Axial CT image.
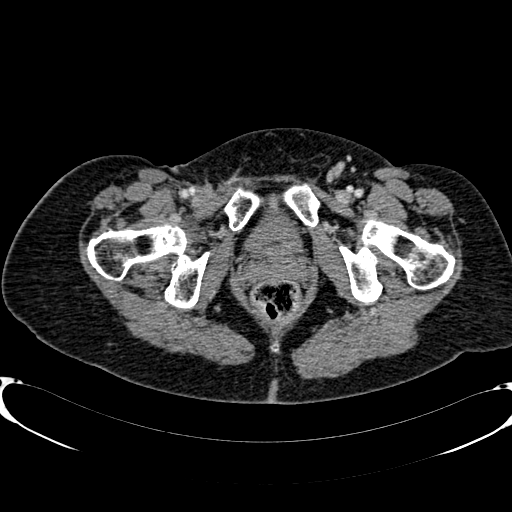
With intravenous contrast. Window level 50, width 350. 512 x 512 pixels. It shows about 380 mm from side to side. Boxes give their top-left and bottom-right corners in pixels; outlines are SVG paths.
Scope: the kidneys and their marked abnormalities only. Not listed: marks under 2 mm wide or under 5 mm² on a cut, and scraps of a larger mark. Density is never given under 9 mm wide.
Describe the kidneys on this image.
No kidney is on this slice, which lies roughly 18 cm below the level of the kidneys.